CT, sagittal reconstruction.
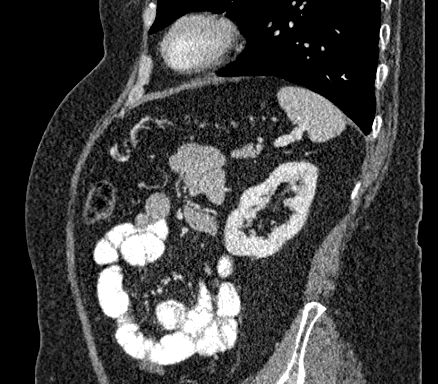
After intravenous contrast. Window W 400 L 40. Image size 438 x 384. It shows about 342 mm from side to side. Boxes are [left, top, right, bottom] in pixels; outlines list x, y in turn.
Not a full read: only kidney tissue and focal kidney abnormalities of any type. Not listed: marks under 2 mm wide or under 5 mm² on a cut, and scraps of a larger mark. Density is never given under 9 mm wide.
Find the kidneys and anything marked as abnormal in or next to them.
Left kidney [223, 159, 320, 260].
[{"finding": "lesion", "kidney": "left", "site": "lower pole", "size": "0.6 x 0.5 cm", "location": "[248, 253, 258, 262]"}]